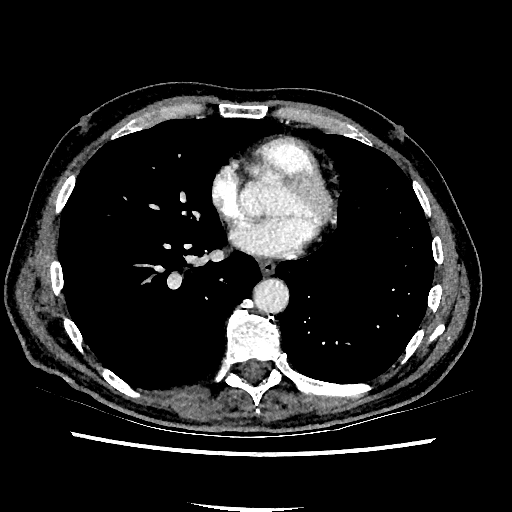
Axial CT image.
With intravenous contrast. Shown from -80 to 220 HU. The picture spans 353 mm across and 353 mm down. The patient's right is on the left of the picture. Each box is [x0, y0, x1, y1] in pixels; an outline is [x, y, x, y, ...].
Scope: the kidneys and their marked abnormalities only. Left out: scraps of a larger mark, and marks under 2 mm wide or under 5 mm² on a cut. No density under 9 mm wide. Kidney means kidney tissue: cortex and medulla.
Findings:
No kidney is on this slice, which lies about 8 cm above the level of the kidneys.